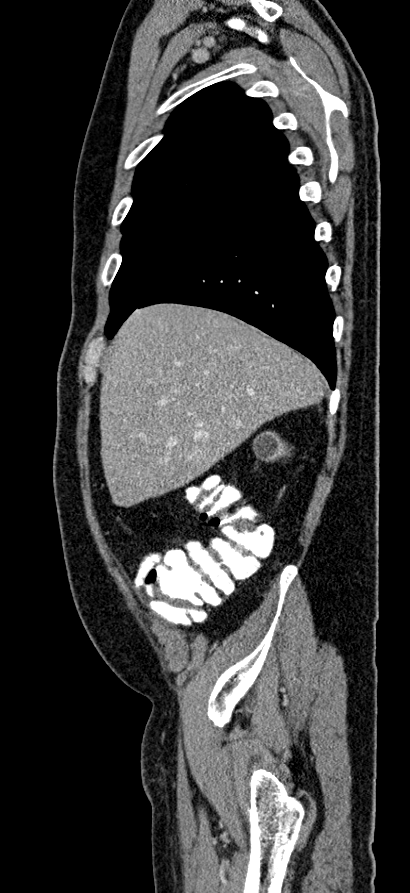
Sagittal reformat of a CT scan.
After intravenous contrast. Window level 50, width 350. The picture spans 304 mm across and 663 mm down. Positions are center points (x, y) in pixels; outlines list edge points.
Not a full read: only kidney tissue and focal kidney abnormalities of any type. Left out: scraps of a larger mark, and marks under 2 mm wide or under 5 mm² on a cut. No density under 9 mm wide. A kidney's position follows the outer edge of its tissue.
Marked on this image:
Right kidney tissue: outline (266, 432) (276, 432) (280, 435) (282, 441) (291, 450) (291, 455) (288, 458) (285, 458) (283, 460) (275, 463) (269, 463) (264, 459) (271, 456) (278, 446) (277, 442) (274, 438) (271, 436) (262, 436) (261, 434).
19 x 18 mm focal abnormality of the right kidney, anterior part, at center (265, 447); average density 5 HU, near water density.